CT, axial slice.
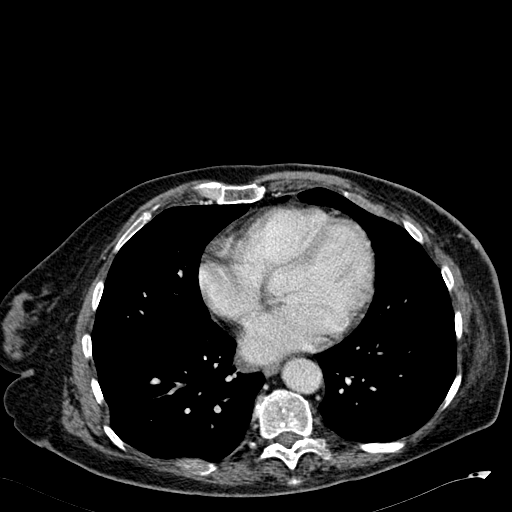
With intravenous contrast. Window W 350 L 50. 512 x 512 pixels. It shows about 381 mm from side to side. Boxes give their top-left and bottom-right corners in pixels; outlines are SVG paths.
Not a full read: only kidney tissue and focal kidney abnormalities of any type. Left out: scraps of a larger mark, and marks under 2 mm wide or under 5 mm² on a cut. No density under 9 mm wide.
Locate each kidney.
This slice is about 6 cm above the level of the kidneys and shows no kidney.
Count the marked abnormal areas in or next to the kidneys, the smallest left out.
None.